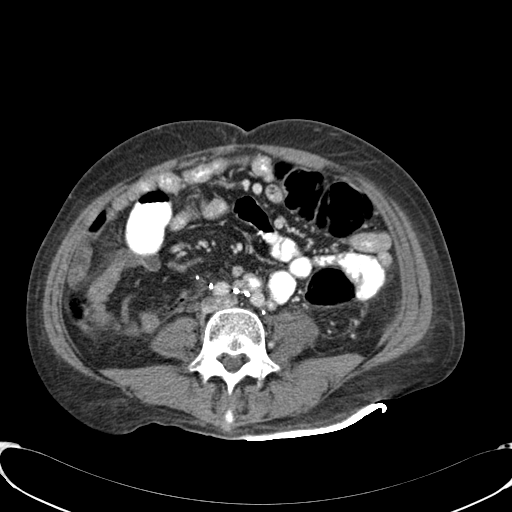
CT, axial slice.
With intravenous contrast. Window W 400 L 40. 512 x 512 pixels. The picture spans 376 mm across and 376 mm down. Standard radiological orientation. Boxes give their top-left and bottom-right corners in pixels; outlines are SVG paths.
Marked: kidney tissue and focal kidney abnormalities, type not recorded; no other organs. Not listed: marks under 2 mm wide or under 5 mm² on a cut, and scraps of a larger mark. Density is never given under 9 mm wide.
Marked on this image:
The slice lies below the level of the kidneys, by less than 3 cm; no kidney tissue is cut.